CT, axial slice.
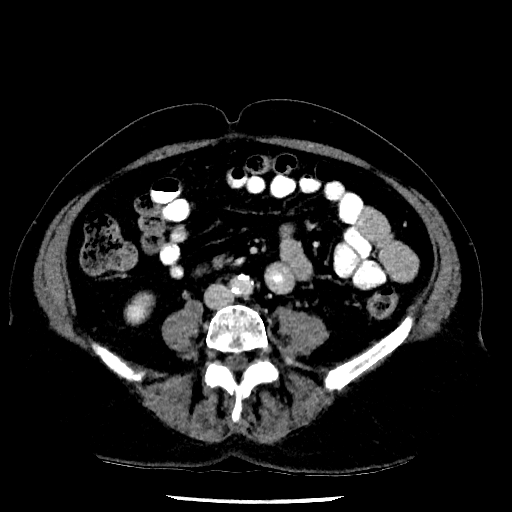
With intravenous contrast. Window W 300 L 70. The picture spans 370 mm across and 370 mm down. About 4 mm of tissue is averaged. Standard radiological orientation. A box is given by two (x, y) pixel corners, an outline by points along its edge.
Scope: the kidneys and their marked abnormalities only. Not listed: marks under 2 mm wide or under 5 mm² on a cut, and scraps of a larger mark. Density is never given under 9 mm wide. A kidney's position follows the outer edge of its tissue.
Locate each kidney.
Right kidney tissue: (125, 295)-(152, 324), at the level of its lower third. No left kidney on this image.
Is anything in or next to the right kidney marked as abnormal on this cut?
No. No focal abnormality is recorded in the right kidney on this cut.
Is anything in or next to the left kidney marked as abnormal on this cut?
No.